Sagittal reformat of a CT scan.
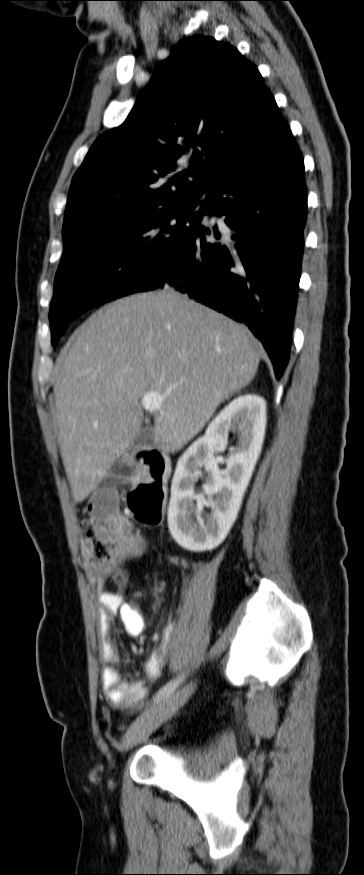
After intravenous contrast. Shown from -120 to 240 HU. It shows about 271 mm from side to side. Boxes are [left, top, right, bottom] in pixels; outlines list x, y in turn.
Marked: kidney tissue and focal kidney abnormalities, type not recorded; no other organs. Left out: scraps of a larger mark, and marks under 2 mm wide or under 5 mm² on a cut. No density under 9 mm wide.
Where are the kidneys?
Right kidney [165, 391, 269, 554].
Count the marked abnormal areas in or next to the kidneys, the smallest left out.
None.
The right kidney shows no marked abnormality here.